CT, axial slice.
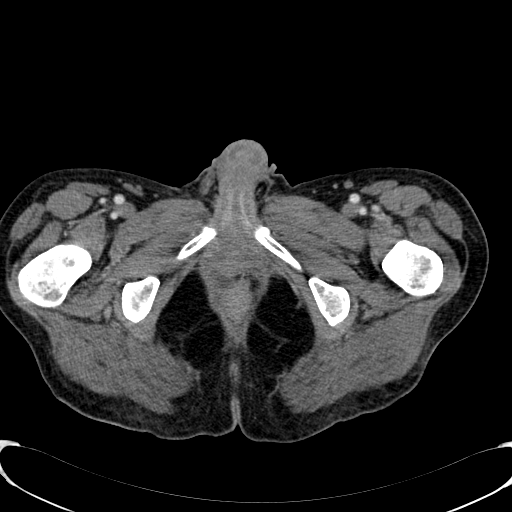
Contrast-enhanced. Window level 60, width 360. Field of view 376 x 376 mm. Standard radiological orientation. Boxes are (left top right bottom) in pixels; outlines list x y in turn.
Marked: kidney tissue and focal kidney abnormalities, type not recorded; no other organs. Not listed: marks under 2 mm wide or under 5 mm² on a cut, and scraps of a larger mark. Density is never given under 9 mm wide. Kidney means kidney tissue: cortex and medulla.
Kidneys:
No kidney is on this slice, which lies about 20 cm below the level of the kidneys.